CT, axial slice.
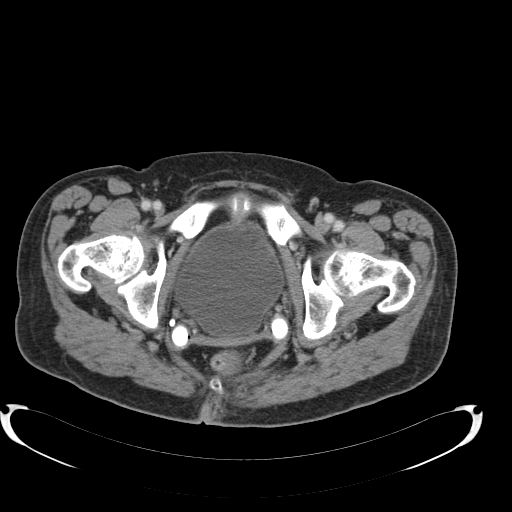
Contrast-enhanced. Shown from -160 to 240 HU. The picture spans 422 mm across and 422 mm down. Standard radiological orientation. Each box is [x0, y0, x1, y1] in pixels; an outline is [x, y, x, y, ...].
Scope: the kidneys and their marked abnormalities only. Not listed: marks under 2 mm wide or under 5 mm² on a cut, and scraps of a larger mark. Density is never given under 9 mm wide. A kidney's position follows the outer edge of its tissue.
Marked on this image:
This slice is about 19 cm below the level of the kidneys and shows no kidney.